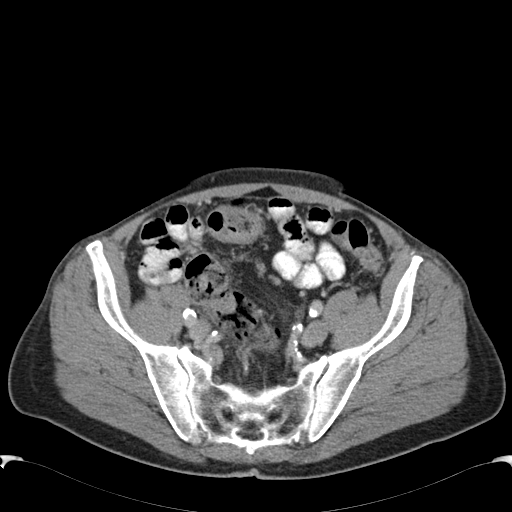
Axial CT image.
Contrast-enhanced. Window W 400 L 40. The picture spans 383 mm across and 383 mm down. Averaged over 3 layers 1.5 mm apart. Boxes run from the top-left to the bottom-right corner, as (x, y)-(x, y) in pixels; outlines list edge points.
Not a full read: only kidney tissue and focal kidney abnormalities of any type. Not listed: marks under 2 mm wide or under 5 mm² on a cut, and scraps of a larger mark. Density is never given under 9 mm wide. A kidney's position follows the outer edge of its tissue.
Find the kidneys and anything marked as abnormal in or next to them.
This slice is roughly 10 cm below the level of the kidneys and shows no kidney.